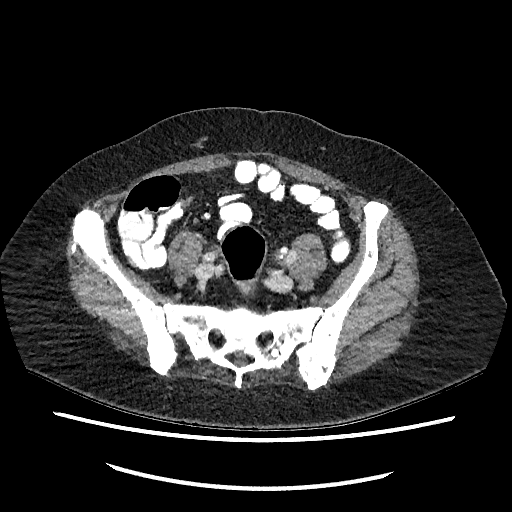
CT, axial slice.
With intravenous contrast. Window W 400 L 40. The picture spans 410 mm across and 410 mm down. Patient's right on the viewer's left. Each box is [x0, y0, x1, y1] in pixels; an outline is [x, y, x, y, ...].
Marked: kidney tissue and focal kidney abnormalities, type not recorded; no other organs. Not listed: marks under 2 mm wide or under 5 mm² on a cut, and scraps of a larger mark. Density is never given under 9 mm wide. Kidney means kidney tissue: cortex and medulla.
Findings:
No kidney is on this slice, which lies about 4 cm below the level of the kidneys.